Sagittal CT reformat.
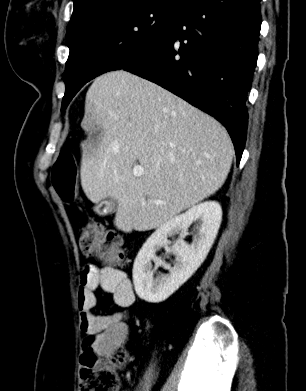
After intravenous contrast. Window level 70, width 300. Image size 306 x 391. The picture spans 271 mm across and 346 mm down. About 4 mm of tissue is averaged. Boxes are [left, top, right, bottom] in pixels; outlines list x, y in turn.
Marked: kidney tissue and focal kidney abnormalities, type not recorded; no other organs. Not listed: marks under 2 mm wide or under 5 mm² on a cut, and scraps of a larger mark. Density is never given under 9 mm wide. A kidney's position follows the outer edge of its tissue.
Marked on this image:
Right kidney [131, 198, 224, 306].
No focal abnormality is recorded in the right kidney on this cut.